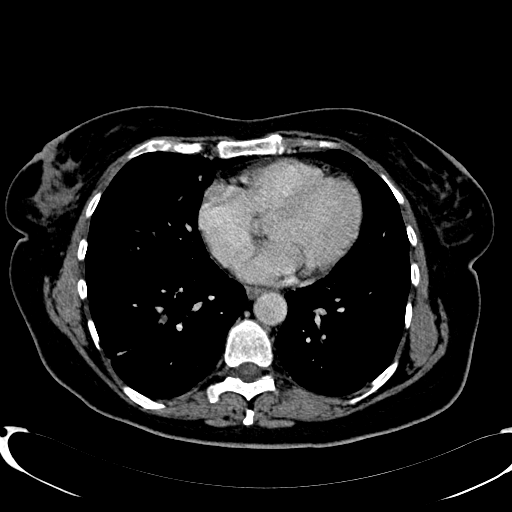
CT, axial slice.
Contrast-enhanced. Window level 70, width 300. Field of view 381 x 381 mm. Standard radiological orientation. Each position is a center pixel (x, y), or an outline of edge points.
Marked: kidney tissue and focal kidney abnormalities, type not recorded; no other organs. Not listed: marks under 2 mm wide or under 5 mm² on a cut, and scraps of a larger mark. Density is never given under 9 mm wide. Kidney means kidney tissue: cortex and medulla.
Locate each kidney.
This slice is about 9 cm above the level of the kidneys and shows no kidney.
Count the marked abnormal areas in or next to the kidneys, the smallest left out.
None.